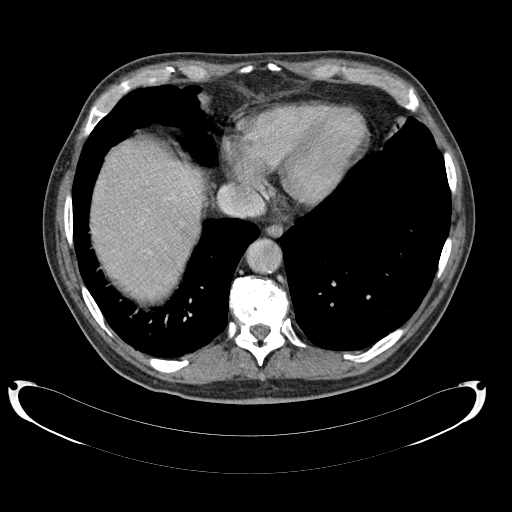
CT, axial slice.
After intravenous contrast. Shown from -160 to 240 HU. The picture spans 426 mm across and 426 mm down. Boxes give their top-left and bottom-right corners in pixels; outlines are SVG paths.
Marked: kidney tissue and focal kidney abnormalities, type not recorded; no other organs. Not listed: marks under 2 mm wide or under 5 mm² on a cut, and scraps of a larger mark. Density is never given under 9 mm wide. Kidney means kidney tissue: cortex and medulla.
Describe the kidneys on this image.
The slice lies above the level of the kidneys, by roughly 5 cm; no kidney tissue is cut.